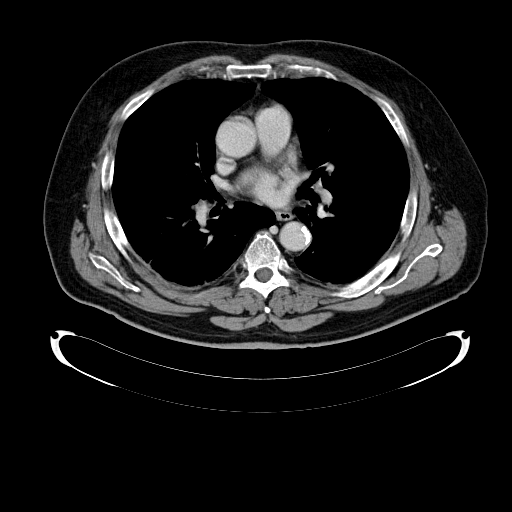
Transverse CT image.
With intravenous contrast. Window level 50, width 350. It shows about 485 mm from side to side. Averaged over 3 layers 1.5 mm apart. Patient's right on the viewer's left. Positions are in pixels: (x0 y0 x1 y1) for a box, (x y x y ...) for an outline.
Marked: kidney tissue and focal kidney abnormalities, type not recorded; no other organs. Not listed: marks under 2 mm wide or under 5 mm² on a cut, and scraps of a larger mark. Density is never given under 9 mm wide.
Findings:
This slice is roughly 14 cm above the level of the kidneys and shows no kidney.